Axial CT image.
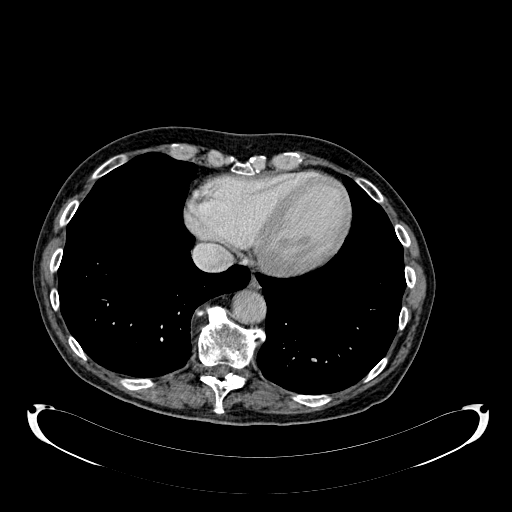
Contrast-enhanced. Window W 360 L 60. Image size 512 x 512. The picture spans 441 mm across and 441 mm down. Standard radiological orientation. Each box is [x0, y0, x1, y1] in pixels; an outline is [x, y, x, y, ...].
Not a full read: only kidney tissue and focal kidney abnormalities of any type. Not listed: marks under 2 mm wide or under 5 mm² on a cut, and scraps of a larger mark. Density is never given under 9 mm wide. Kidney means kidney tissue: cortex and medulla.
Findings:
No kidney is on this slice, which lies about 4 cm above the level of the kidneys.